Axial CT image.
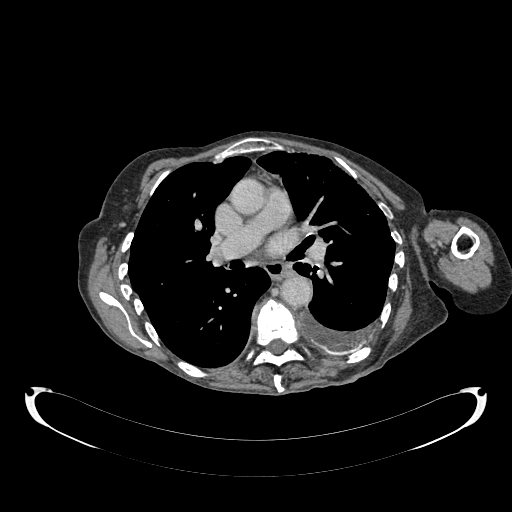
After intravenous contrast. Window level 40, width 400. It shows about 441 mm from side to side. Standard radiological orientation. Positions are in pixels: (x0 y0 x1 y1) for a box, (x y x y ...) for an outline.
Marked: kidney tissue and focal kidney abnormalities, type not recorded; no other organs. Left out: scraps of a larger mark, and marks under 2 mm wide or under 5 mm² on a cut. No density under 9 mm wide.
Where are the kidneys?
The slice lies above the level of the kidneys, by roughly 12 cm; no kidney tissue is cut.
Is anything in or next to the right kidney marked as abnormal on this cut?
No.
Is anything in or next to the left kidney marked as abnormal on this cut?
No.